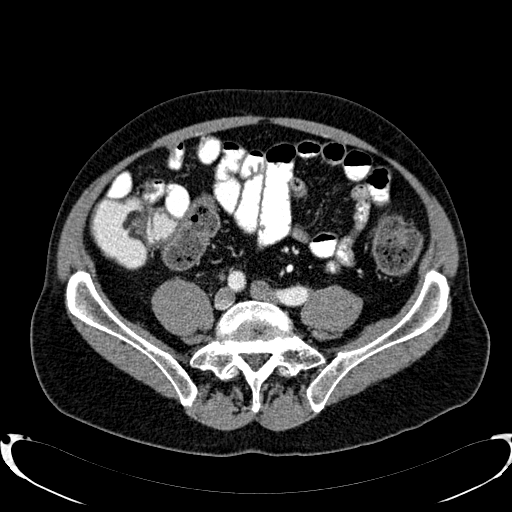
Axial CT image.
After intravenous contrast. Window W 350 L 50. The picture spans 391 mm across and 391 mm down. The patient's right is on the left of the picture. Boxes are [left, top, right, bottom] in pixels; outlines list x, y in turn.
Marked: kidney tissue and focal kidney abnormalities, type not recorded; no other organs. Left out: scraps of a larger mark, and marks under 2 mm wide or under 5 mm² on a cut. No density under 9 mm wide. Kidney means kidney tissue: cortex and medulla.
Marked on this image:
No kidney is on this slice, which lies roughly 4 cm below the level of the kidney.